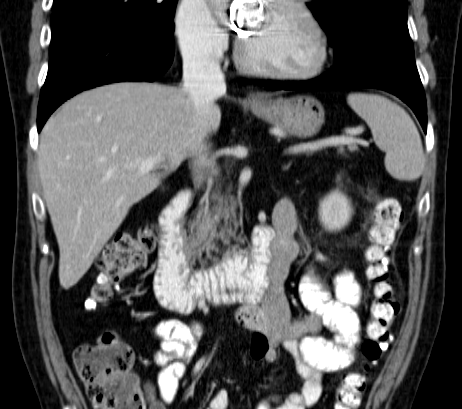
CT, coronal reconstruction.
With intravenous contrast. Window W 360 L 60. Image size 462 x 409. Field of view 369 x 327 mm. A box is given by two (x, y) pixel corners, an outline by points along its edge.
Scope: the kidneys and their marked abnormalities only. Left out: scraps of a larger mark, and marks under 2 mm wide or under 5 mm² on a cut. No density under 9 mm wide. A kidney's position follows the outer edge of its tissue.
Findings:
The right kidney is not seen on this cut. Left kidney (318, 190)-(352, 233).